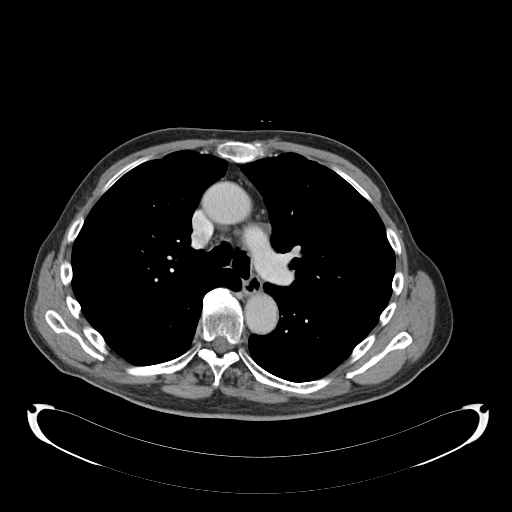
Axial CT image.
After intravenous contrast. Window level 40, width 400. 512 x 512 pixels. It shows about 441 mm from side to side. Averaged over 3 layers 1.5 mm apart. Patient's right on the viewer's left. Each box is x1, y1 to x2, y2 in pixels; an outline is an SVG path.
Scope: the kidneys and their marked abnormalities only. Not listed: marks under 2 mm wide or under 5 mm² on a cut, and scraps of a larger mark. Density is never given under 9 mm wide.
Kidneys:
The slice lies above the level of the kidneys, by about 16 cm; no kidney tissue is cut.